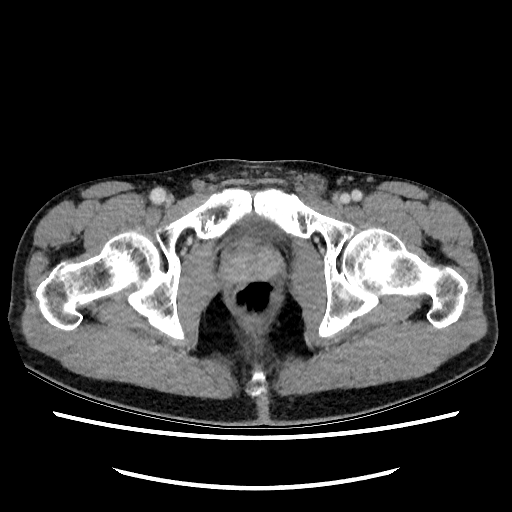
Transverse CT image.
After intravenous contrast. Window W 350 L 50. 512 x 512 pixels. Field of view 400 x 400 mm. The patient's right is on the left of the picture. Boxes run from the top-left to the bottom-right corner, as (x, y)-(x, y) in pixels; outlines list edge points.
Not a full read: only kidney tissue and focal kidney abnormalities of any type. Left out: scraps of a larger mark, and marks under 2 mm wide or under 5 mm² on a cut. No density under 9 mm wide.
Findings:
The slice lies below the level of the kidneys, by about 21 cm; no kidney tissue is cut.